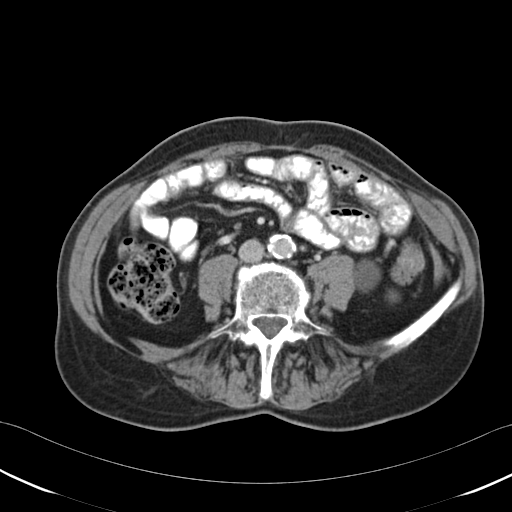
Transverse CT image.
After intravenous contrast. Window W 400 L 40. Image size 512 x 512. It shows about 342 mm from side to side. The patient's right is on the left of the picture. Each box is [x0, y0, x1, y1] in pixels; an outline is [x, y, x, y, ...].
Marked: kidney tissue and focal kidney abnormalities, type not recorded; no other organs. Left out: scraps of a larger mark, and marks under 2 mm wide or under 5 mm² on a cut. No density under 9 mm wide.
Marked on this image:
The right kidney ends at about this level. Left kidney tissue: [386, 289, 400, 303].
- The left kidney has a focal lesion of 2.3 x 2.0 cm, at [351, 257, 382, 294]; average density 10 HU, near water density.